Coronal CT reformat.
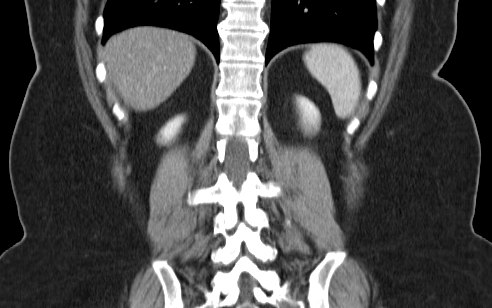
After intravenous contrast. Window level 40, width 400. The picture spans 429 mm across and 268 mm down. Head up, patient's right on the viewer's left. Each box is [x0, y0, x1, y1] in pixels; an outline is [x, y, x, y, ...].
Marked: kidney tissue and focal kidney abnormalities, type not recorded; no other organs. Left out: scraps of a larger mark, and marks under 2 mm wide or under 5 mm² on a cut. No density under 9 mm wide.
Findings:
Right kidney tissue: outline [180, 116, 183, 118, 183, 122, 181, 125, 179, 134, 175, 138, 174, 141, 171, 143, 160, 144, 158, 139, 161, 128, 168, 121, 170, 121, 173, 118]. Left kidney tissue: outline [297, 97, 307, 98, 315, 105, 319, 111, 320, 124, 319, 127, 314, 131, 307, 131, 304, 125, 301, 122, 300, 113, 297, 105].